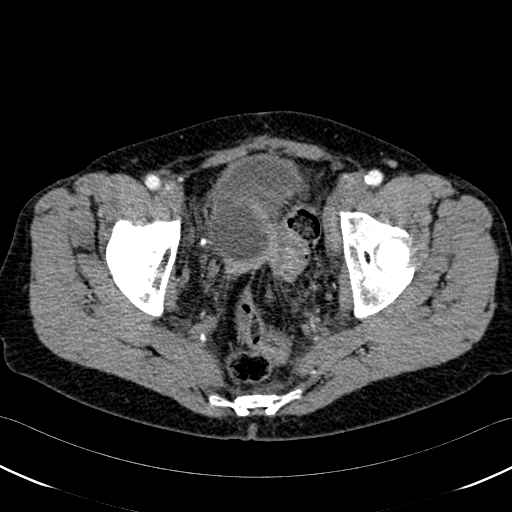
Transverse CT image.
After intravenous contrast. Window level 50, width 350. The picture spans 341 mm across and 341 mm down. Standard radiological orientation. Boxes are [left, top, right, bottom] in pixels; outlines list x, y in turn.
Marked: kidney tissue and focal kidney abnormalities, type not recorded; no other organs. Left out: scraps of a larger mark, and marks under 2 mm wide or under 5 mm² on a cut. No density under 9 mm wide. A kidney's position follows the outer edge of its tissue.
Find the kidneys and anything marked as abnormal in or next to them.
This slice is roughly 16 cm below the level of the kidneys and shows no kidney.